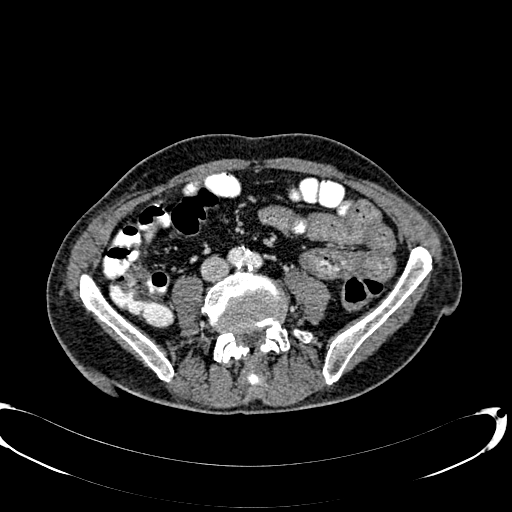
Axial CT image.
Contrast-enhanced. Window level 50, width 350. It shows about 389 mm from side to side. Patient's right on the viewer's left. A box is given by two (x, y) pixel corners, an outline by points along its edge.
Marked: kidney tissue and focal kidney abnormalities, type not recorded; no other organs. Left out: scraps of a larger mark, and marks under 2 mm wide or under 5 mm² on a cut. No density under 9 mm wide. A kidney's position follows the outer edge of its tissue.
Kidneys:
The slice lies below the level of the kidney, by about 3 cm; no kidney tissue is cut.